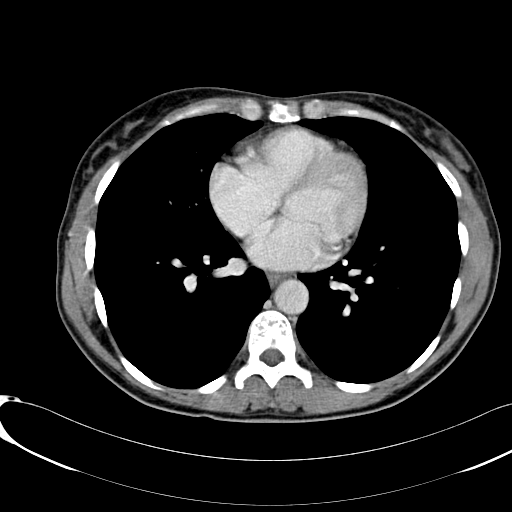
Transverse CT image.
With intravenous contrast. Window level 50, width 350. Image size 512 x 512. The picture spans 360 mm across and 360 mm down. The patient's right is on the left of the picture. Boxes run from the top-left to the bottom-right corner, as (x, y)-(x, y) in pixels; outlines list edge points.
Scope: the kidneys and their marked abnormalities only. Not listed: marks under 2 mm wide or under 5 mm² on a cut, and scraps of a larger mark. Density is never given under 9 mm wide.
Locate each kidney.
The slice lies above the level of the kidneys, by roughly 7 cm; no kidney tissue is cut.
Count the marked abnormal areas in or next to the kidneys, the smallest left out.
None.